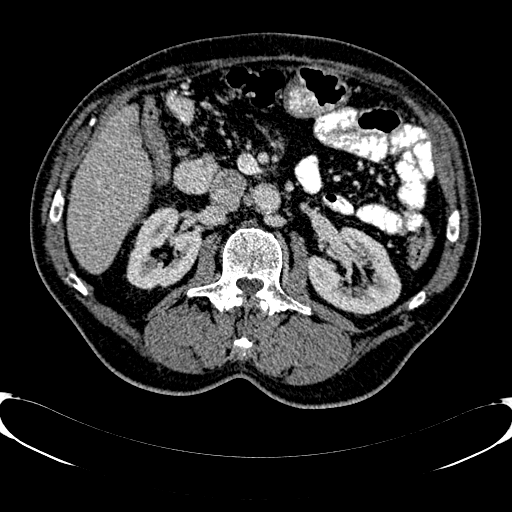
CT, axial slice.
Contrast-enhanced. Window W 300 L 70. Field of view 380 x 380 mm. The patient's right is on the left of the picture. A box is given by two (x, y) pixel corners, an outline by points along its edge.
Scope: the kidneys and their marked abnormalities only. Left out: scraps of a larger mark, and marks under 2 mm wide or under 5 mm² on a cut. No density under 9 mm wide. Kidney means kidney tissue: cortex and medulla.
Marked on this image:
Right kidney tissue: (126, 206)-(204, 291). Left kidney (306, 225)-(403, 315), at the level of its interpolar region.
No lesion is recorded in the left kidney on this cut.